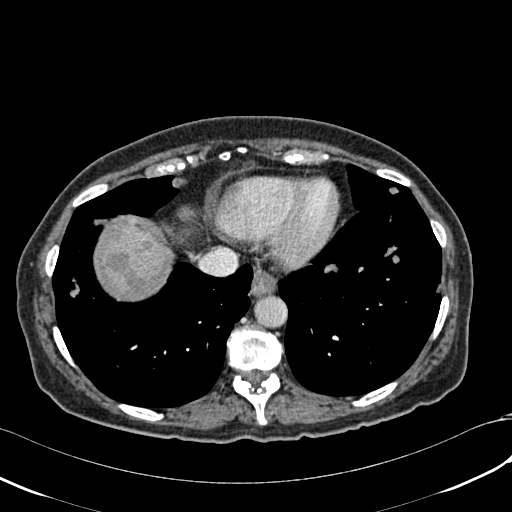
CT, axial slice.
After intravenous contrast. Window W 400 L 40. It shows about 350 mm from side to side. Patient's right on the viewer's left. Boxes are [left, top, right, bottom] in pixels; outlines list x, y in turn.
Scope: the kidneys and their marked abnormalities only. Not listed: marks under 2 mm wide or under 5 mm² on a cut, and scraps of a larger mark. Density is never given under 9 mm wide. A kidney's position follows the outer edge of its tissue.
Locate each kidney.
The slice lies above the level of the kidneys, by about 6 cm; no kidney tissue is cut.
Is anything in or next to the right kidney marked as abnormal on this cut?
No.
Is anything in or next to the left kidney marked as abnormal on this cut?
No.